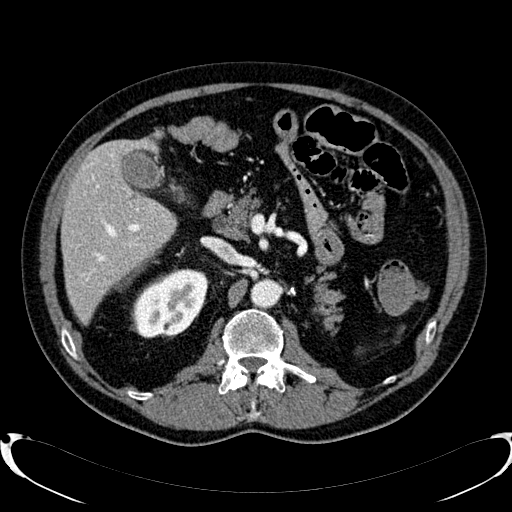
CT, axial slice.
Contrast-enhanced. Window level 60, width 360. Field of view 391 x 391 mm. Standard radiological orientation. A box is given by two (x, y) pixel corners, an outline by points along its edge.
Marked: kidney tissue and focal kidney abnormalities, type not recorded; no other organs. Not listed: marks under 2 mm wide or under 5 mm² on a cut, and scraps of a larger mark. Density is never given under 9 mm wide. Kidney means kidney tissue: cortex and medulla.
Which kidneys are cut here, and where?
Right kidney tissue: (132, 268)-(209, 340), cut through its upper pole. No left kidney on this image.
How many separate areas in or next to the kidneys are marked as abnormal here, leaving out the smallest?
One.
- The right kidney has an abnormality of 7 by 5 mm, posterior part, at (162, 322)-(172, 332).